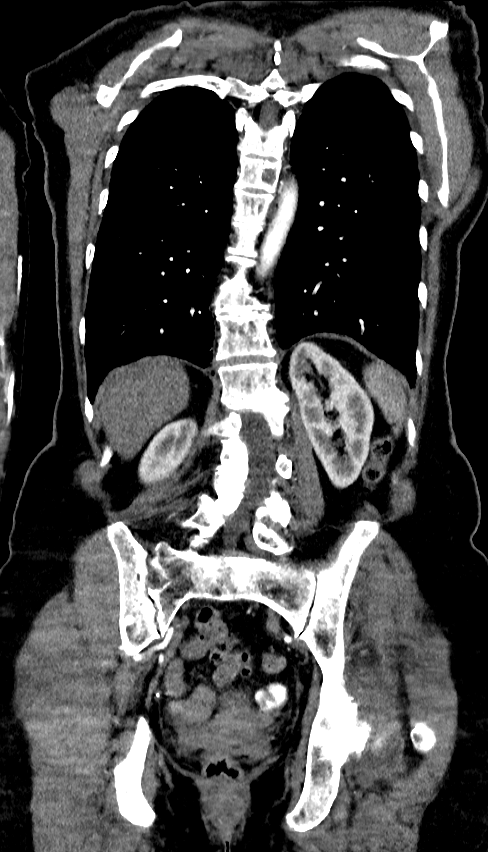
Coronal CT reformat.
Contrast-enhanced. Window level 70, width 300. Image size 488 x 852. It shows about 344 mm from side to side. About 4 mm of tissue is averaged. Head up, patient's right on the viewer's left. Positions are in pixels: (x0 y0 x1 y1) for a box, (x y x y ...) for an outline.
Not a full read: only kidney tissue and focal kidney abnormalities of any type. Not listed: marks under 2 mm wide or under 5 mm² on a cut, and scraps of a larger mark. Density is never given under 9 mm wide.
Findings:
Right kidney tissue: outline (185 419 189 419 196 424 196 434 191 441 192 446 182 463 172 472 166 474 160 479 143 479 140 476 140 464 152 440 167 425). Left kidney tissue: outline (302 343 313 343 318 345 324 352 338 361 366 392 374 411 374 420 369 441 368 456 357 478 351 484 344 487 338 486 333 482 309 440 302 421 297 395 292 387 291 377 289 374 292 351).
No focal abnormality is marked in either kidney on this image.